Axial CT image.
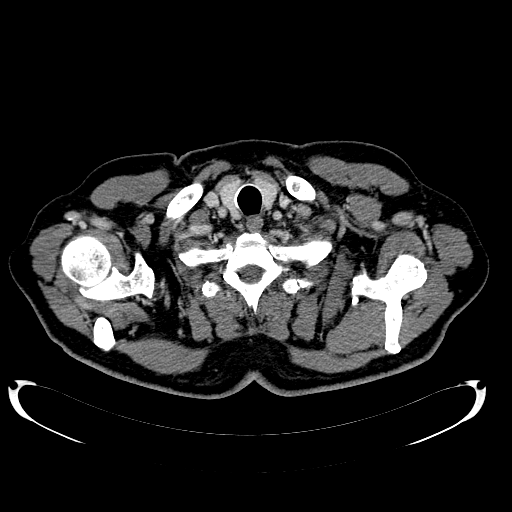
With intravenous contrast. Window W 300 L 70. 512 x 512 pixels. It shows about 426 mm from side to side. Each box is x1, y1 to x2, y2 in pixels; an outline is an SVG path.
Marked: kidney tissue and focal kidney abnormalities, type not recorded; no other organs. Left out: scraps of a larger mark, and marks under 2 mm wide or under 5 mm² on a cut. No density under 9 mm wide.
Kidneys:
This slice is about 27 cm above the level of the kidneys and shows no kidney.